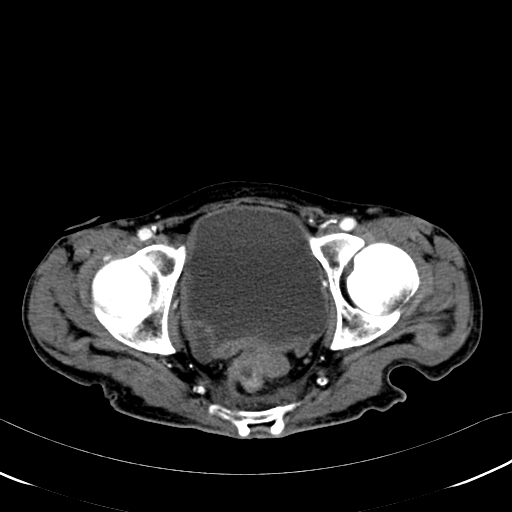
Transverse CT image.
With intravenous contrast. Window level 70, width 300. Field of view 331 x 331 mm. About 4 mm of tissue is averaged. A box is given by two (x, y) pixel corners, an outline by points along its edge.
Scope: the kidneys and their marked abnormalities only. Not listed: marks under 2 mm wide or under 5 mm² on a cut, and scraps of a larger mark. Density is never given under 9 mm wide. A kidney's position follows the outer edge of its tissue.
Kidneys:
The slice lies below the level of the kidneys, by about 18 cm; no kidney tissue is cut.